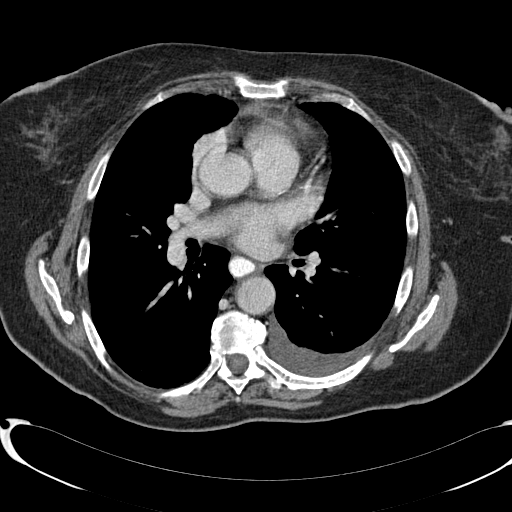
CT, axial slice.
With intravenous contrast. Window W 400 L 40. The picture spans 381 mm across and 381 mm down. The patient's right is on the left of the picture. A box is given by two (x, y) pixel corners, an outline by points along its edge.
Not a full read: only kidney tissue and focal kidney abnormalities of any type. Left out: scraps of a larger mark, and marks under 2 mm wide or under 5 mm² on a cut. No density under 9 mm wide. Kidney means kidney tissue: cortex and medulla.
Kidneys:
No kidney is on this slice, which lies about 12 cm above the level of the kidneys.